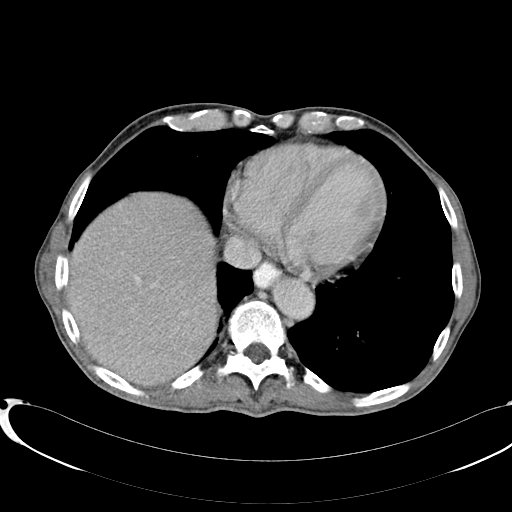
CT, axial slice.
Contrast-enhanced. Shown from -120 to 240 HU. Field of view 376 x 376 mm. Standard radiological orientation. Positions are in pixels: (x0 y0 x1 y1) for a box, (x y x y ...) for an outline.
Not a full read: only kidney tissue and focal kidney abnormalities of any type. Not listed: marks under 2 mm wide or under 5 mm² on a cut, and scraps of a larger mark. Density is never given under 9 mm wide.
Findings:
No kidney is on this slice, which lies roughly 5 cm above the level of the kidneys.